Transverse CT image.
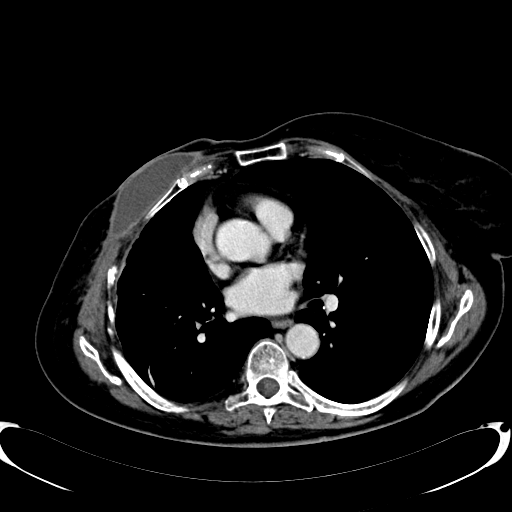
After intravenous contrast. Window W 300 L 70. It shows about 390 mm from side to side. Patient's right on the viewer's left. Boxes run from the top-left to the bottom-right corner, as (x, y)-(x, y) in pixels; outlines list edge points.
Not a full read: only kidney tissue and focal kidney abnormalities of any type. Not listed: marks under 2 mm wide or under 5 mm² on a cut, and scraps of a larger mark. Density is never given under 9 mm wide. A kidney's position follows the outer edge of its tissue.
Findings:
No kidney is on this slice, which lies about 14 cm above the level of the kidney.